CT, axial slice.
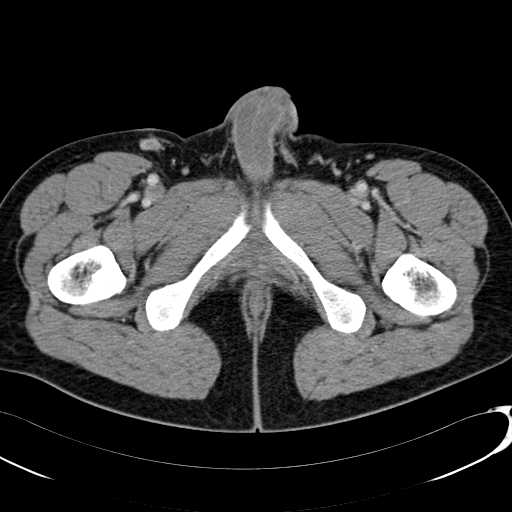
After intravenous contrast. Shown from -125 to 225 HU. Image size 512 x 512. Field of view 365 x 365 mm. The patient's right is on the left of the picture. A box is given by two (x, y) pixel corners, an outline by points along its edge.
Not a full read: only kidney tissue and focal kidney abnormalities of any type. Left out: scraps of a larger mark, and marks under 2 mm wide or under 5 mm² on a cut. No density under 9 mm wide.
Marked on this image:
The slice lies below the level of the kidneys, by roughly 25 cm; no kidney tissue is cut.